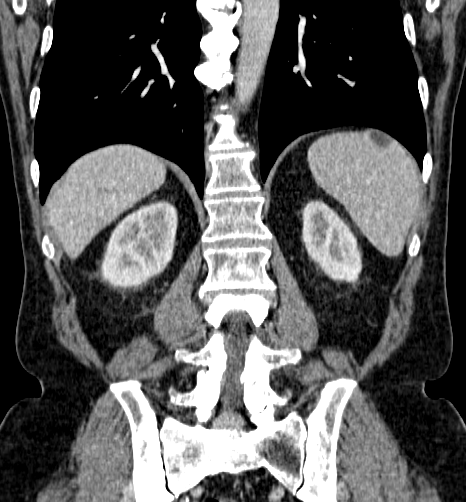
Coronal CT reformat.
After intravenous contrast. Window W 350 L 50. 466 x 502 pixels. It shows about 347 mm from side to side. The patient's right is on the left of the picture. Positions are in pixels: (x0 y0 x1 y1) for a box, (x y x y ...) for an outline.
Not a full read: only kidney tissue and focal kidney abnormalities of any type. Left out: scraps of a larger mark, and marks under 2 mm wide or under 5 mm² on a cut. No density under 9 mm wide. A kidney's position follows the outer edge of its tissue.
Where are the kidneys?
The right renal parenchyma is at (98 200 180 292). Left kidney tissue: (300 198 364 286).
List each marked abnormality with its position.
No focal abnormality is recorded in either kidney on this cut.